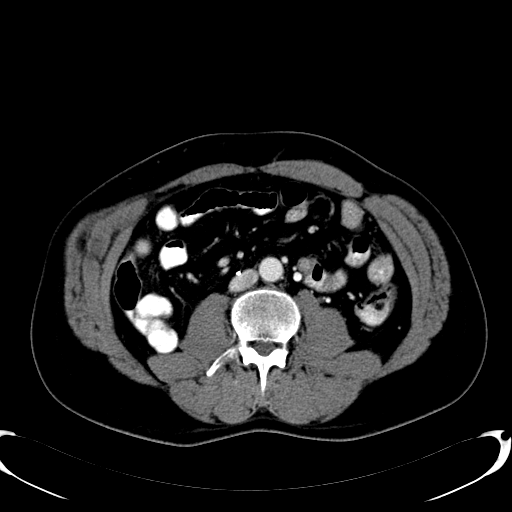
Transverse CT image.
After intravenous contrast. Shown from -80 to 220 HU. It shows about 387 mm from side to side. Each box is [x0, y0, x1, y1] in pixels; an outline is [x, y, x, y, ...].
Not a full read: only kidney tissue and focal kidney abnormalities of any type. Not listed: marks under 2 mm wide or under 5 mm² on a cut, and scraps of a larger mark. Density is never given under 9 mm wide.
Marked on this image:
This slice is less than 3 cm below the level of the kidney and shows no kidney.